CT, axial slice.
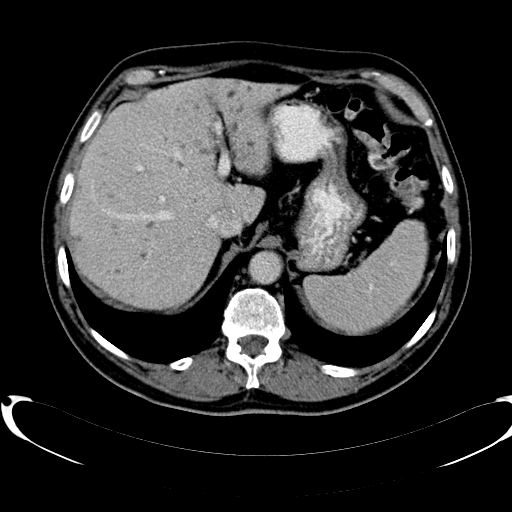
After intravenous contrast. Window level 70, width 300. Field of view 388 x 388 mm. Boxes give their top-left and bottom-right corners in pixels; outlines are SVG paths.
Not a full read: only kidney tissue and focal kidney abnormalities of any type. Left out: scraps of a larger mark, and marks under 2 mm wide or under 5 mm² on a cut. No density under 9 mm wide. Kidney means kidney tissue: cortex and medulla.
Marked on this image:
This slice is roughly 4 cm above the level of the kidneys and shows no kidney.